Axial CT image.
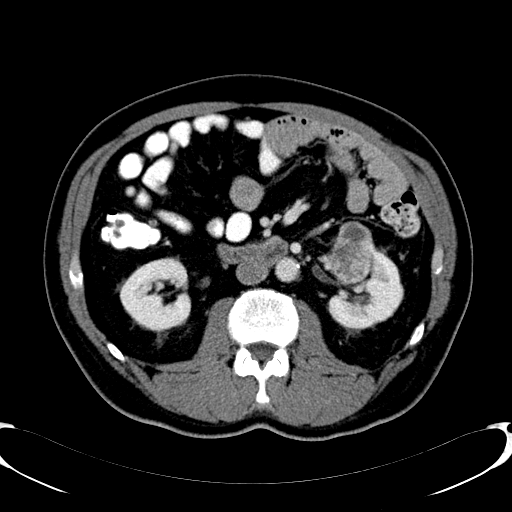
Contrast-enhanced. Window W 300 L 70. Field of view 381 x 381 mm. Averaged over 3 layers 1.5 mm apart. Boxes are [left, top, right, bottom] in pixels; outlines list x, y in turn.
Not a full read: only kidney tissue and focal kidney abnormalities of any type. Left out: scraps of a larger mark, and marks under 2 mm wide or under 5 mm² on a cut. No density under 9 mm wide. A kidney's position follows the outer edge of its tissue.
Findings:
Right kidney tissue: [118, 257, 193, 334]. Left kidney tissue: outline [375, 248, 381, 254, 392, 260, 400, 271, 401, 281, 404, 290, 404, 297, 401, 305, 387, 320, 375, 326, 368, 328, 352, 328, 342, 326, 333, 320, 329, 311, 329, 301, 333, 296, 339, 294, 347, 298, 345, 300, 346, 301, 349, 300, 354, 303, 368, 303, 370, 301, 372, 296, 367, 290, 367, 286, 364, 280, 370, 274, 369, 274, 371, 269], cut through its interpolar region.
[{"finding": "focal abnormality", "kidney": "left", "site": "anterior part", "size": "47 x 33 mm", "density": "about 75 HU inside, hypodense to the adjacent parenchyma (140 HU)", "location": "outline [349, 221, 358, 221, 370, 230, 374, 248, 374, 256, 370, 273, 362, 282, 358, 284, 343, 283, 331, 272, 330, 266, 328, 264, 328, 255, 332, 251, 335, 243, 334, 239, 339, 233, 340, 227, 344, 223]"}]
No focal abnormality is marked in the right kidney on this image.